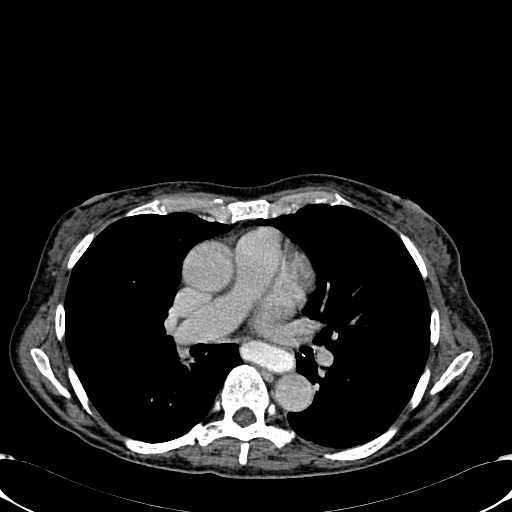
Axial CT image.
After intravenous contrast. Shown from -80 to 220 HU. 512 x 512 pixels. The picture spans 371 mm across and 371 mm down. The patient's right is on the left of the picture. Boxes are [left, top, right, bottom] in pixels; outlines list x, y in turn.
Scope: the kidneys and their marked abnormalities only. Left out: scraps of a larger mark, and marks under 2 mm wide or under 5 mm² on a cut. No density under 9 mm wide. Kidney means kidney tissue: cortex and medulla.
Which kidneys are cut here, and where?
This slice is roughly 17 cm above the level of the kidneys and shows no kidney.
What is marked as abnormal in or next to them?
None.